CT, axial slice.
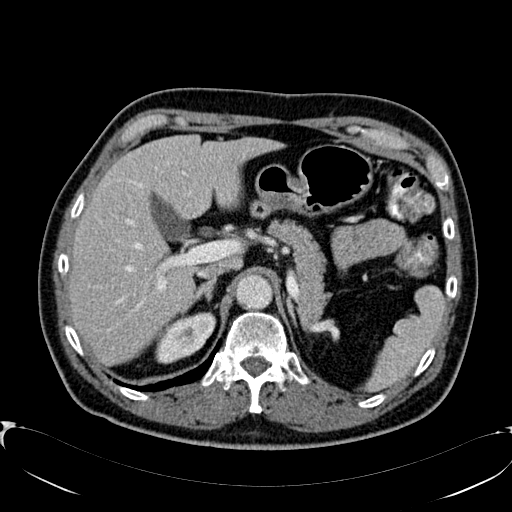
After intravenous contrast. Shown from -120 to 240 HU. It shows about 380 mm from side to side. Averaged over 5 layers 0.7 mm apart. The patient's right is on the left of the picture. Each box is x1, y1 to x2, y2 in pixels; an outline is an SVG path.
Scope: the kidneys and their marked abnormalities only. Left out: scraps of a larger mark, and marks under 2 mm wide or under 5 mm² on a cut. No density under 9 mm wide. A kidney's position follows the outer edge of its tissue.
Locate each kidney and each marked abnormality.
Right kidney tissue: outline M203 314L212 315L214 317L215 323L213 332L204 345L194 353L185 357L175 359L168 364L160 361L158 359V345L170 327L181 319L190 318Z, cut through its upper pole. The left kidney is not seen on this cut.
The right kidney shows no marked lesion here.